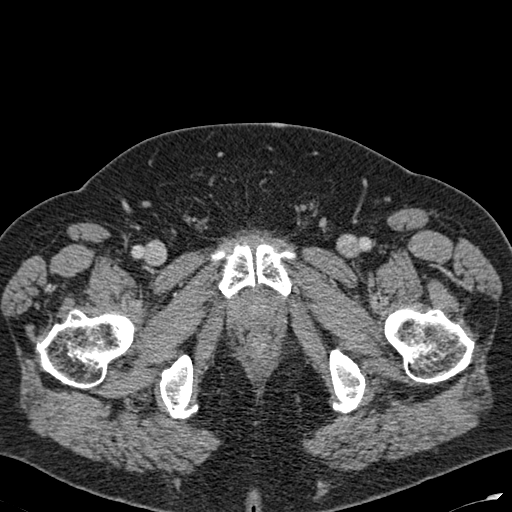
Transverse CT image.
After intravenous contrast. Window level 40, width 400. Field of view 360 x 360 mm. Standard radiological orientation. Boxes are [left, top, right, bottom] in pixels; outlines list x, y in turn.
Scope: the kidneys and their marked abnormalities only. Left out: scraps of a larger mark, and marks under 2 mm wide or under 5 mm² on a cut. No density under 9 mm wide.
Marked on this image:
No kidney is on this slice, which lies roughly 22 cm below the level of the kidneys.